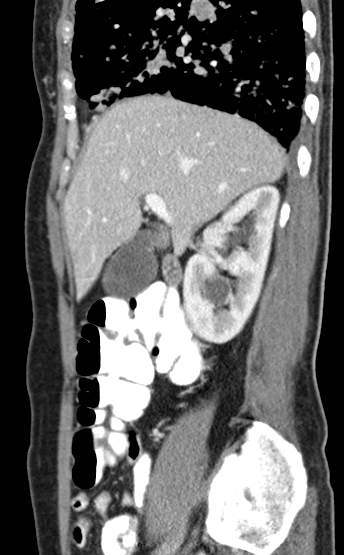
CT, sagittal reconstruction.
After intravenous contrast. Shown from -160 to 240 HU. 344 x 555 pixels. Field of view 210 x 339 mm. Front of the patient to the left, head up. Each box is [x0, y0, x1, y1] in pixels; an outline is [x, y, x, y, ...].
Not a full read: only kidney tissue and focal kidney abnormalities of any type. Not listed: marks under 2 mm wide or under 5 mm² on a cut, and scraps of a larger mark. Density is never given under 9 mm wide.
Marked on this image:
Right kidney [181, 184, 282, 346].
Focal lesion of the right kidney, 16 mm, at [204, 278, 231, 305]; attenuation near 20 HU, near water density.